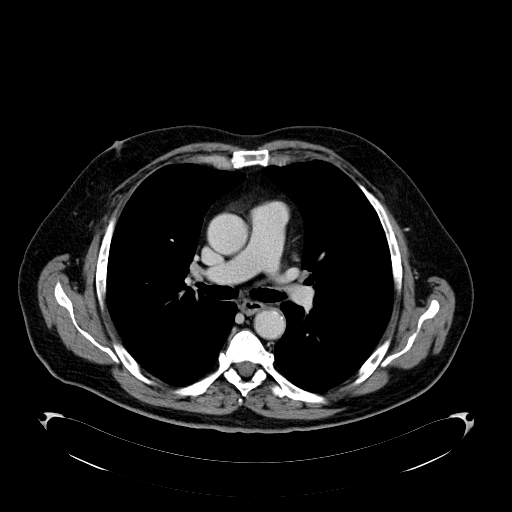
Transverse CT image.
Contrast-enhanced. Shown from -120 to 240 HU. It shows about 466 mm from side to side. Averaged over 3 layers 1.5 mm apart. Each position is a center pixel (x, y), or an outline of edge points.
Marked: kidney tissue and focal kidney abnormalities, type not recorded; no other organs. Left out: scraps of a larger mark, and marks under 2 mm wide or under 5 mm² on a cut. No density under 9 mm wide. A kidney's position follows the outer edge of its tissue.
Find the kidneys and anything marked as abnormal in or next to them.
No kidney is on this slice, which lies about 19 cm above the level of the kidneys.